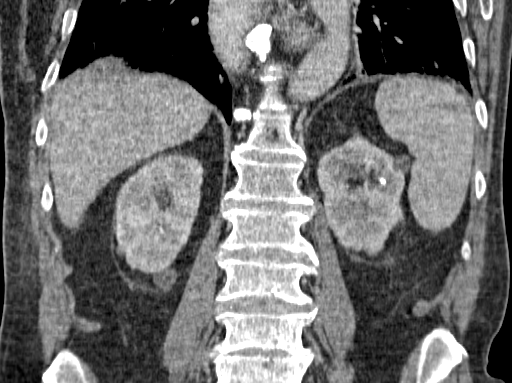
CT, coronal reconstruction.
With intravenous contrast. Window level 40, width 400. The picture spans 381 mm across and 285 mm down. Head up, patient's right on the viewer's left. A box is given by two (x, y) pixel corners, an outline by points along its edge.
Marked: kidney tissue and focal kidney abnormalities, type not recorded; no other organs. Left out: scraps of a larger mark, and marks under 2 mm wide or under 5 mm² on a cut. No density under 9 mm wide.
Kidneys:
Right kidney tissue: outline (169, 155) (184, 155) (186, 157) (194, 157) (202, 165) (202, 177) (200, 182) (200, 208) (196, 219) (191, 227) (189, 238) (183, 248) (177, 253) (176, 258) (171, 267) (151, 276) (149, 274) (141, 272) (136, 268) (130, 268) (126, 261) (127, 257) (125, 253) (121, 250) (116, 236) (117, 225) (115, 208) (120, 188) (145, 163) (152, 159) (157, 159) (159, 157) (167, 157). Left kidney tissue: outline (355, 135) (361, 135) (377, 147) (383, 149) (392, 157) (396, 157) (393, 165) (399, 173) (404, 173) (405, 178) (405, 184) (400, 199) (403, 218) (401, 222) (399, 224) (396, 224) (390, 231) (383, 250) (381, 250) (377, 254) (368, 254) (361, 250) (356, 250) (354, 248) (346, 248) (337, 235) (333, 232) (326, 218) (324, 199) (317, 178) (319, 161) (323, 155) (330, 151) (331, 149) (335, 149).
1.8 x 1.5 cm focal lesion of the right kidney, medial lower pole, at (152, 267)-(177, 291); attenuation near 20 HU, near water density. The left kidney has a focal lesion of 1.5 x 1.2 cm, lateral upper pole, at (392, 154)-(411, 174); attenuation near 15 HU, lower than the kidney tissue beside it (about 90 HU).
Impression: two marked focal lesions on this image; the largest, on the right, measures 1.8 x 1.5 cm.